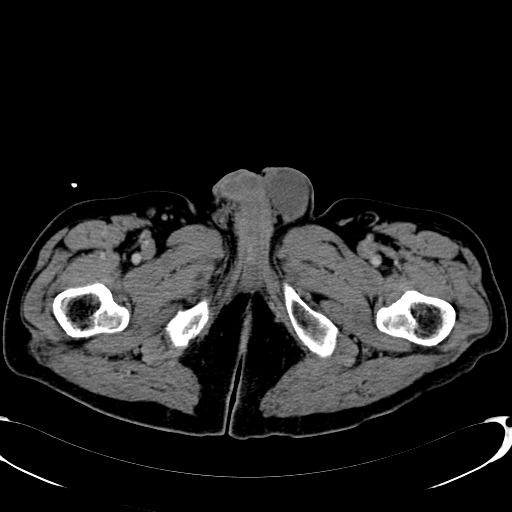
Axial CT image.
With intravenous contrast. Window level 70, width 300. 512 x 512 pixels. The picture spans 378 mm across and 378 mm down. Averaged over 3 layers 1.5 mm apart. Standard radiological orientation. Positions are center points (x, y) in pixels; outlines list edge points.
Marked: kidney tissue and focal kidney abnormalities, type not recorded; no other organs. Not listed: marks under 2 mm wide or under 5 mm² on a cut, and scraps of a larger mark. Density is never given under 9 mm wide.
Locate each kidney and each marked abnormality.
No kidney is on this slice, which lies about 21 cm below the level of the kidneys.